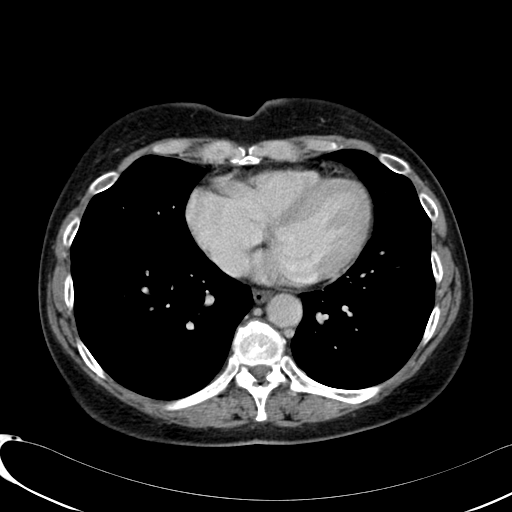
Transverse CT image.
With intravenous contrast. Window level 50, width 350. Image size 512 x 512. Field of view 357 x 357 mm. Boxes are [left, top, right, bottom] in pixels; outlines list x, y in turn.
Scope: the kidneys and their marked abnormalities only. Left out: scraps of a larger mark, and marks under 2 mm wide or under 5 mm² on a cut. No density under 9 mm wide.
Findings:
This slice is roughly 8 cm above the level of the kidneys and shows no kidney.